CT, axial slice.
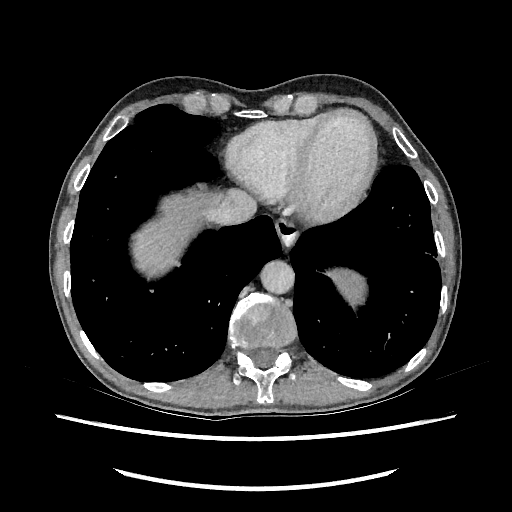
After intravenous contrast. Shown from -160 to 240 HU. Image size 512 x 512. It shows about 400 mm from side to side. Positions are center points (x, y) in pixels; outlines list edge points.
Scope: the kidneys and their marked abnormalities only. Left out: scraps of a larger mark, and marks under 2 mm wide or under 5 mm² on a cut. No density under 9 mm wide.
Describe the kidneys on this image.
This slice is less than 3 cm above the level of the kidneys and shows no kidney.